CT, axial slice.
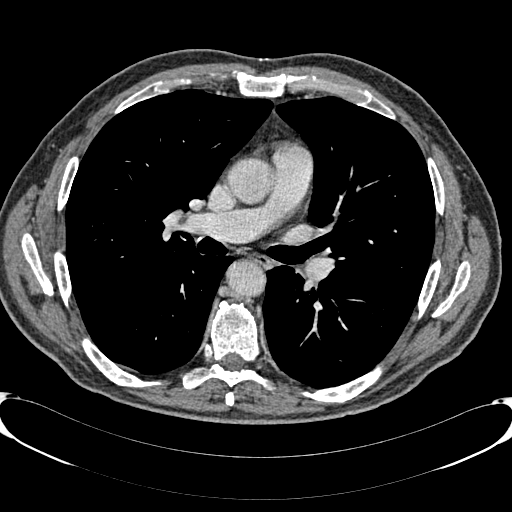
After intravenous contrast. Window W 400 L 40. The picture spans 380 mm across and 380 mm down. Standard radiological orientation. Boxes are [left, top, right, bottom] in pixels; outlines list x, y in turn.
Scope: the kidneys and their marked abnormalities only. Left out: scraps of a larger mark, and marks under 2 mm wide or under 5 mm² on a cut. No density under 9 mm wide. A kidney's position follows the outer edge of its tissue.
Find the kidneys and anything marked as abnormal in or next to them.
This slice is roughly 15 cm above the level of the kidneys and shows no kidney.